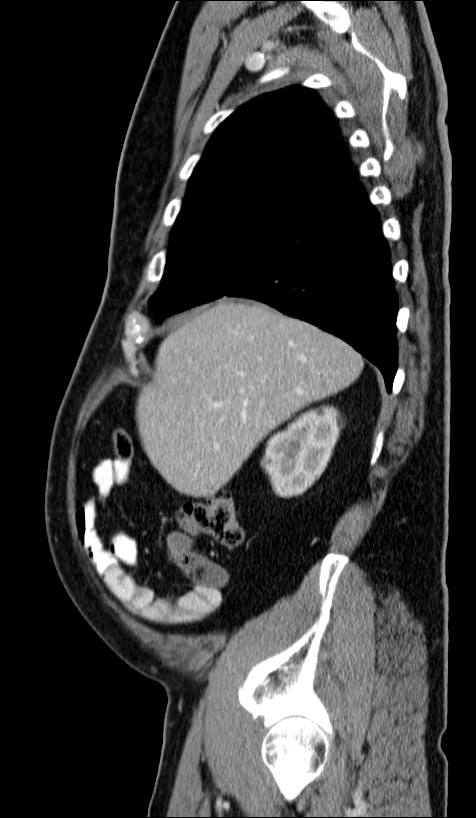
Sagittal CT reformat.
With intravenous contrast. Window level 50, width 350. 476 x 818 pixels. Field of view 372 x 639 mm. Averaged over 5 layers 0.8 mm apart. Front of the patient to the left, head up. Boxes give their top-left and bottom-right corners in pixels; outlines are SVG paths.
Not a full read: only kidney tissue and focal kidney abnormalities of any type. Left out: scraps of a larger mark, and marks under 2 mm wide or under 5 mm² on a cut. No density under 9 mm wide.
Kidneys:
Right kidney tissue: outline M326 408L335 410L339 413L337 418V424L341 428L336 444L330 454L328 462L315 482L306 490L297 495H279L265 469V465L271 463V460L268 458L262 462L268 441L276 433L282 430H287L289 424L303 414L309 411H315L316 414L321 418L324 415V410Z.
Abnormality of the right kidney, anterior part, 6 x 5 mm, at x1=263 y1=457 x2=272 y2=466.
8 x 7 mm abnormality of the right kidney, at x1=315 y1=406 x2=326 y2=419.
Abnormality of the right kidney, at x1=336 y1=415 x2=347 y2=428; only its edge is cut here.